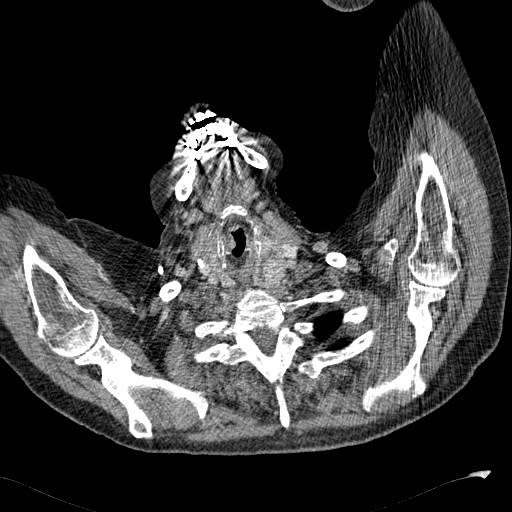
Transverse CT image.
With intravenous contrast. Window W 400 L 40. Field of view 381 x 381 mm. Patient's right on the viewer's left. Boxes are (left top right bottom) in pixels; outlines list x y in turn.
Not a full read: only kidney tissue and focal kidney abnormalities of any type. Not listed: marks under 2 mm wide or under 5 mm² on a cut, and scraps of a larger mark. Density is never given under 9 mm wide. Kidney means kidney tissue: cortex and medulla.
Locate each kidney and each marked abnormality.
No kidney is on this slice, which lies about 21 cm above the level of the kidneys.